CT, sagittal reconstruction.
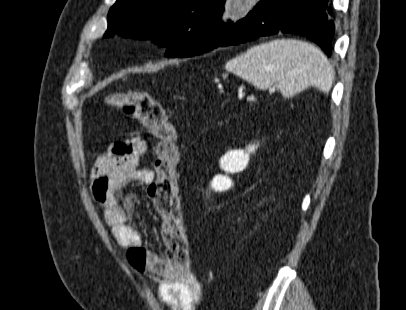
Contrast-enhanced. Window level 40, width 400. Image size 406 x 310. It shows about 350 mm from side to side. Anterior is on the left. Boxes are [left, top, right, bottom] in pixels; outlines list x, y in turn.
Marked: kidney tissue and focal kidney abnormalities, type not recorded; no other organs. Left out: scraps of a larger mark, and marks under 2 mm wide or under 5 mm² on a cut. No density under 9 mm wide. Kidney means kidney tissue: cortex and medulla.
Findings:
Left kidney tissue: in two parts, outline [215, 176, 229, 176, 231, 179, 231, 186, 227, 190, 222, 190, 221, 191, 215, 190, 211, 186, 211, 183] and outline [249, 145, 255, 145, 255, 151, 253, 155, 251, 156, 249, 162, 247, 163, 245, 169, 240, 172, 234, 172, 232, 174, 225, 172, 222, 169, 221, 159, 226, 152, 229, 152, 232, 150, 244, 150].
No lesion is recorded in the left kidney on this cut.